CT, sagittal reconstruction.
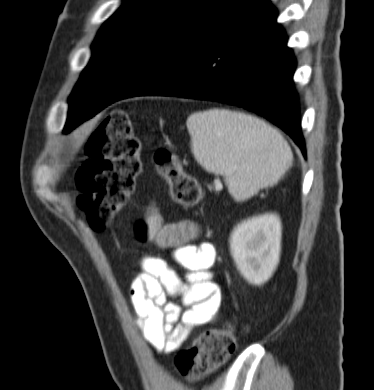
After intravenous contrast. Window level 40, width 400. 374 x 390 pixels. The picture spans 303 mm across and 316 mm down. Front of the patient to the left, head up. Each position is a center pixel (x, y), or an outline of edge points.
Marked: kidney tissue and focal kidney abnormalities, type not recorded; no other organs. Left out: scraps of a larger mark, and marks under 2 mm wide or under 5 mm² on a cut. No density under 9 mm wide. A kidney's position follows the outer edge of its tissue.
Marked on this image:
Left kidney tissue: outline (263, 214) (275, 214) (280, 218) (282, 228) (281, 254) (280, 261) (271, 278) (266, 283) (260, 286) (255, 286) (247, 282) (239, 273) (230, 251) (230, 237) (235, 227) (241, 222).
The left kidney shows no marked focal lesion here.